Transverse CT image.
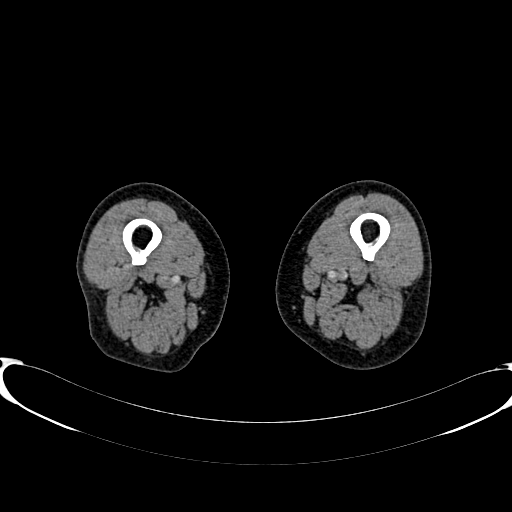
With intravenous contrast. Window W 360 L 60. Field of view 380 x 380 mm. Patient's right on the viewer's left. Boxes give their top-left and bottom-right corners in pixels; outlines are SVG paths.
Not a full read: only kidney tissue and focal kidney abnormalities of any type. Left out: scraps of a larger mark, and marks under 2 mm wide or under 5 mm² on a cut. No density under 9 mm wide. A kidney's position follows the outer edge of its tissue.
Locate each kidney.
No kidney is on this slice, which lies about 41 cm below the level of the kidneys.
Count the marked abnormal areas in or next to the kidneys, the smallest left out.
None.